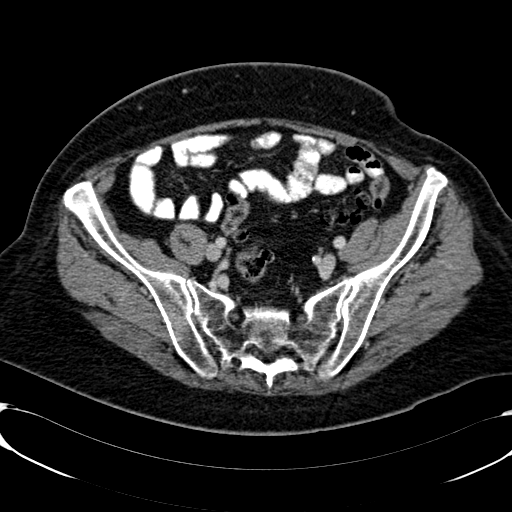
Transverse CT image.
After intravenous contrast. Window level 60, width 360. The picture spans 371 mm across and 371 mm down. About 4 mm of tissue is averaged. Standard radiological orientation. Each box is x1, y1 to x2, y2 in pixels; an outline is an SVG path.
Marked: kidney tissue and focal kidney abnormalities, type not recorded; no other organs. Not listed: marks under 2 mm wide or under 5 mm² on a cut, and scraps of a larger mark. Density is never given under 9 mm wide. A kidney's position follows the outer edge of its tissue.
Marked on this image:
No kidney is on this slice, which lies about 8 cm below the level of the kidneys.